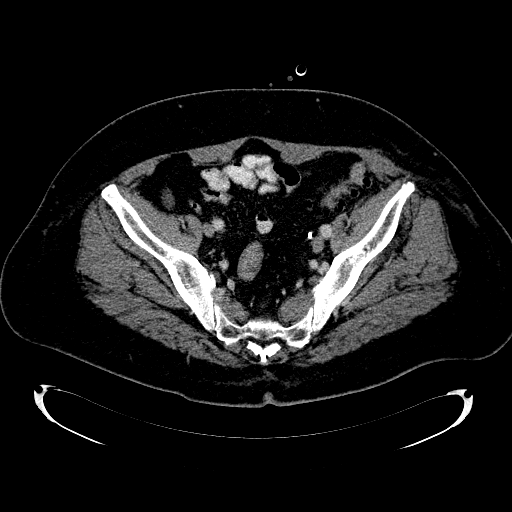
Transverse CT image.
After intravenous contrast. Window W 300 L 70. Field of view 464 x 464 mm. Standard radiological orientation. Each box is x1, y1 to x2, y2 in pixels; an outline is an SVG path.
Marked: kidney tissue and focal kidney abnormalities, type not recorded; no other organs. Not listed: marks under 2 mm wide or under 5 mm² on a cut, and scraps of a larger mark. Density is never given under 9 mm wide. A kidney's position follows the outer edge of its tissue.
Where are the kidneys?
The slice lies below the level of the kidneys, by roughly 12 cm; no kidney tissue is cut.
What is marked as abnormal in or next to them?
None.